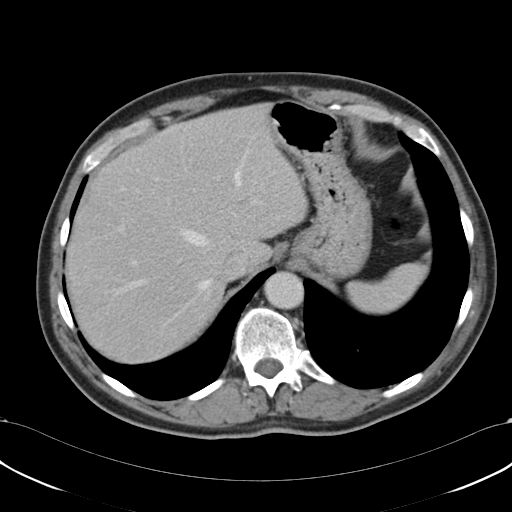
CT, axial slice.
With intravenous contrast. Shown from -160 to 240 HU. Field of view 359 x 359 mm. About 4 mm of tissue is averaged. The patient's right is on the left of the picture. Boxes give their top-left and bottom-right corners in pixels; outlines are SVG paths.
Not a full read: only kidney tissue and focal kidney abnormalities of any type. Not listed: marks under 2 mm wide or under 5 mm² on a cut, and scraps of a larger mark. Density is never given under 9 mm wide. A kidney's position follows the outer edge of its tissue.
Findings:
No kidney is on this slice, which lies roughly 4 cm above the level of the kidneys.